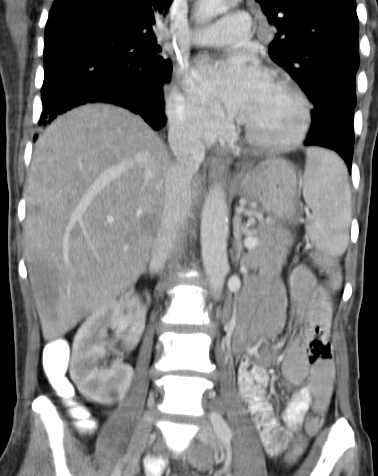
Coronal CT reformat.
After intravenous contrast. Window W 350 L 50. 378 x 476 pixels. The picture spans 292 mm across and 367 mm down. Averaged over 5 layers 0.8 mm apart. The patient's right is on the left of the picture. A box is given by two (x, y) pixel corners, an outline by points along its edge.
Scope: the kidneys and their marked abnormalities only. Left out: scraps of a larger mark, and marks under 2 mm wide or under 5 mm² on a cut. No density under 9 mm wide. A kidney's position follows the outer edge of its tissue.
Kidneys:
The right renal parenchyma is at (68, 295)-(146, 406). No left kidney on this image.
| Finding | Site and notes | Size | Density | Location |
|---|---|---|---|---|
| lesion, right kidney | seen only at its margin on this cut | - | - | (111, 392)-(117, 398) |